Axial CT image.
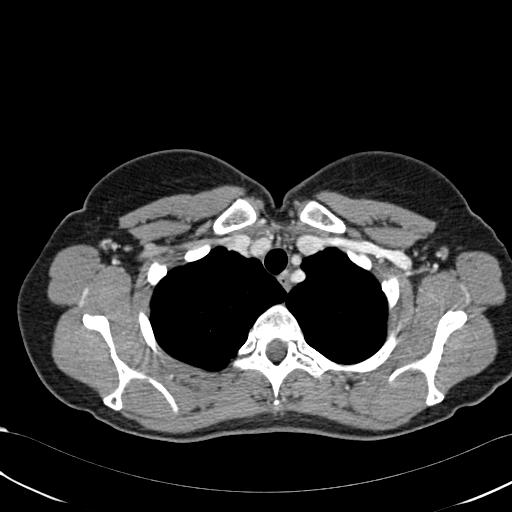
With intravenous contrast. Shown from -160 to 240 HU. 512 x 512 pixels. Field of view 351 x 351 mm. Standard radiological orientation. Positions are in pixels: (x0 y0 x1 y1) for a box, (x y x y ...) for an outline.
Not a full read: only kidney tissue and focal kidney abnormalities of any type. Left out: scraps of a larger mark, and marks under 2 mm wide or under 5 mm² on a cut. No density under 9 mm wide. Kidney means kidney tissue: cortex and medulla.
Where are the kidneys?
This slice is about 20 cm above the level of the kidneys and shows no kidney.
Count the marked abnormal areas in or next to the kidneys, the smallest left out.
None.